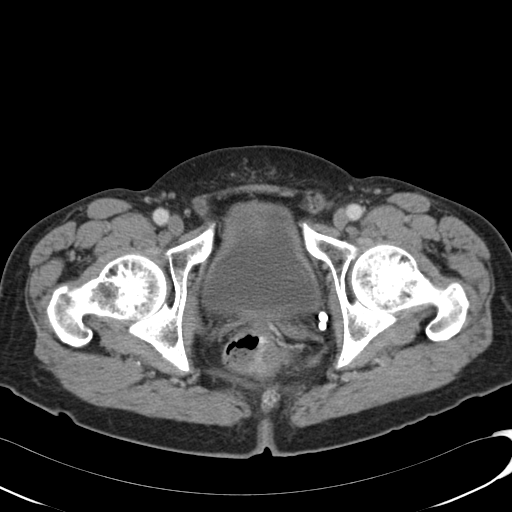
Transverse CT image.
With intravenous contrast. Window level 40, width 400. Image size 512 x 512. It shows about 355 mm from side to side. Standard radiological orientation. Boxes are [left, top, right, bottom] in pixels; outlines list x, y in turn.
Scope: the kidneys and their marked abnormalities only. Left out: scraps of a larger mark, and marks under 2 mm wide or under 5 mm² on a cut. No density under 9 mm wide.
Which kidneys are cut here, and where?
This slice is about 17 cm below the level of the kidneys and shows no kidney.
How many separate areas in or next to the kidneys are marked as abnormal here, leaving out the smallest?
None.